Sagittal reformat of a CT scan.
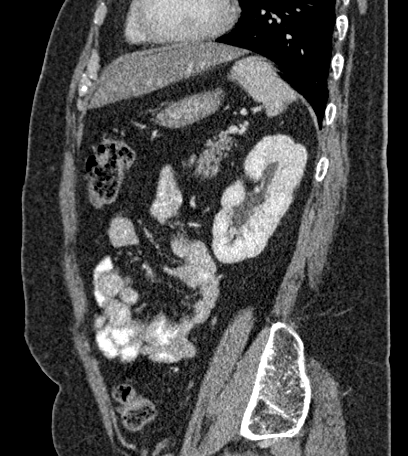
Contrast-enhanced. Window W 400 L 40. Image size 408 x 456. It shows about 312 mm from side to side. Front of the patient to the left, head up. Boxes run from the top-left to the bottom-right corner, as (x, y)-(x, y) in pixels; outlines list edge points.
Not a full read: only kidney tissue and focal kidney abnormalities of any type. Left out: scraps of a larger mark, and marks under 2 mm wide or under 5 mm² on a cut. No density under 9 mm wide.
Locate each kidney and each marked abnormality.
Left kidney tissue: outline (278, 134) (289, 137) (296, 145) (305, 147) (307, 150) (306, 165) (303, 170) (300, 184) (293, 189) (292, 198) (287, 209) (262, 250) (256, 256) (247, 258) (235, 264) (230, 262) (221, 262) (213, 251) (213, 224) (217, 213) (222, 207) (222, 196) (228, 189) (232, 187) (241, 187) (244, 190) (244, 194) (241, 196) (241, 199) (238, 203) (228, 211) (233, 217) (233, 227) (230, 235) (232, 239) (235, 242) (236, 242) (243, 234) (243, 227) (246, 224) (246, 221) (255, 212) (259, 212) (261, 210) (259, 207) (265, 202) (270, 187) (278, 173) (277, 163) (275, 161) (271, 161) (269, 163) (265, 176) (261, 180) (256, 181) (252, 179) (246, 172) (246, 161) (251, 152) (262, 139).
The left kidney shows no marked lesion here.